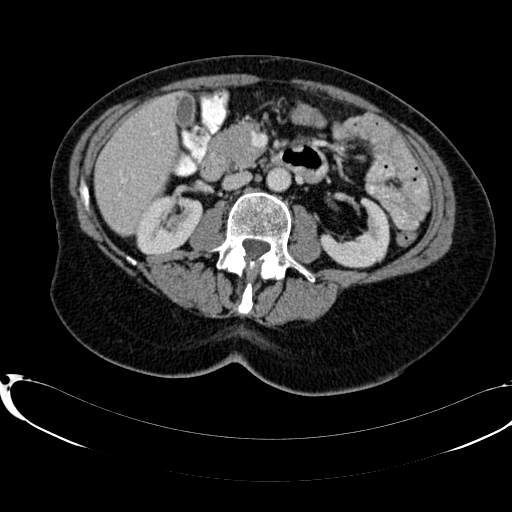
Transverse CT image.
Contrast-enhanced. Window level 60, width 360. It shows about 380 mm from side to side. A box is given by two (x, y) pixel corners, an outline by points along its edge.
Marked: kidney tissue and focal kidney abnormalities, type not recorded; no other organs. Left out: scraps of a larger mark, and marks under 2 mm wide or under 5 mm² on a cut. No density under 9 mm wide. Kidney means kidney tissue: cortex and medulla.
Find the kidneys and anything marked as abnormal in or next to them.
Right kidney (135, 193)-(204, 257); the slice crosses its upper pole. The left renal parenchyma is at (319, 196)-(391, 269), cut through its mid portion.
No focal abnormality is marked in either kidney on this image.